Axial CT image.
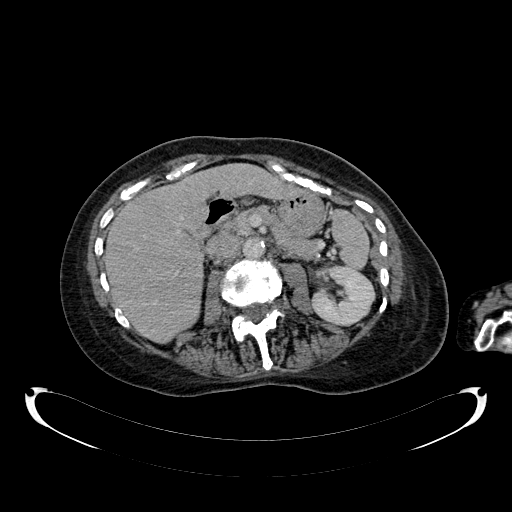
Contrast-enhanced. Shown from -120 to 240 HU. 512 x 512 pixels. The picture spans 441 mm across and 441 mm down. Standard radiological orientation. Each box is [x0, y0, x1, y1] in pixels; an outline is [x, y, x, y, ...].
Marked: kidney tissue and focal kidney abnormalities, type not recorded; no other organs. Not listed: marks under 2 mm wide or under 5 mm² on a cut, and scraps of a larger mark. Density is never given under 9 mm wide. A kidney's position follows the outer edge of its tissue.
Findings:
The right kidney is not seen on this cut. Left kidney [310, 264, 378, 329]; the slice crosses its interpolar region.
No focal abnormality is marked in the left kidney on this image.